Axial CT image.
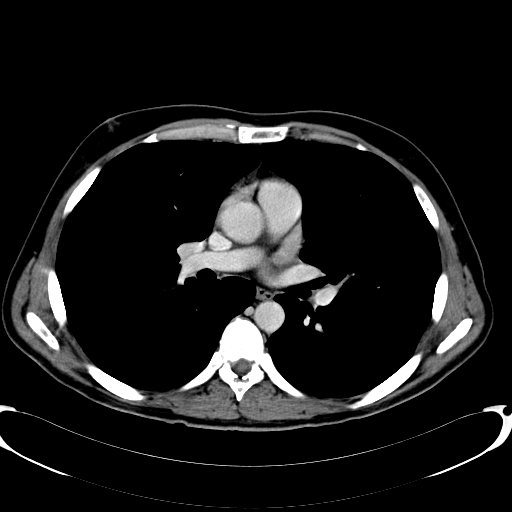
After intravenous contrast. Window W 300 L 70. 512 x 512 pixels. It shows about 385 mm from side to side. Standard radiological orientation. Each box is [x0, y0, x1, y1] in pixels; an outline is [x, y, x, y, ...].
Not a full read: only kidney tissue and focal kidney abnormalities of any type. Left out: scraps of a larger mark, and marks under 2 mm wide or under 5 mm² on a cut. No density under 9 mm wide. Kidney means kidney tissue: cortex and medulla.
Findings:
No kidney is on this slice, which lies roughly 16 cm above the level of the kidneys.